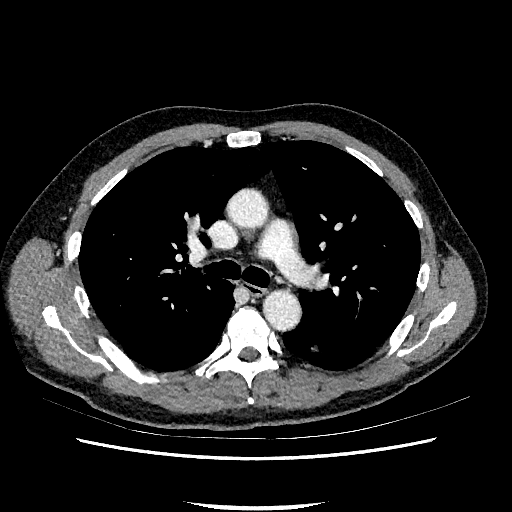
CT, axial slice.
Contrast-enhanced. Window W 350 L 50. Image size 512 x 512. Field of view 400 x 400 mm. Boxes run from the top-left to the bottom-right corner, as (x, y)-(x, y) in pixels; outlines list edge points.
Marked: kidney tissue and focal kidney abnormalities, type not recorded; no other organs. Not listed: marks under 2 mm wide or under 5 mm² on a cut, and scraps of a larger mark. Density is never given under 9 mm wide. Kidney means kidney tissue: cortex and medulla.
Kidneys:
This slice is about 17 cm above the level of the kidneys and shows no kidney.